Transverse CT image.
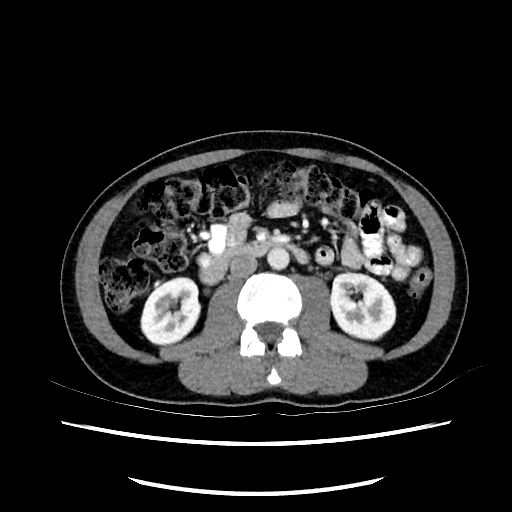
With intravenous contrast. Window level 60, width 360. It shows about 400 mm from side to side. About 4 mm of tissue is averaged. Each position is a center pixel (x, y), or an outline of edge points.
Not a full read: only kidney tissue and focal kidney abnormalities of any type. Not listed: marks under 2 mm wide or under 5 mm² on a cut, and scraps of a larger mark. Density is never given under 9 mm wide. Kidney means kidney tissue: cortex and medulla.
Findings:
Right kidney tissue: outline (177, 278) (189, 278) (195, 283) (198, 290) (197, 302) (201, 307) (200, 315) (194, 327) (184, 338) (173, 344) (157, 344) (151, 341) (143, 331) (142, 314) (152, 293) (165, 286) (162, 284) (168, 283). Left kidney tissue: outline (346, 272) (360, 273) (370, 276) (383, 285) (390, 293) (395, 306) (395, 320) (389, 331) (385, 333) (381, 338) (376, 340) (363, 340) (355, 338) (347, 334) (337, 324) (334, 318) (331, 302) (333, 281) (337, 275).
No focal abnormality is marked in either kidney on this image.